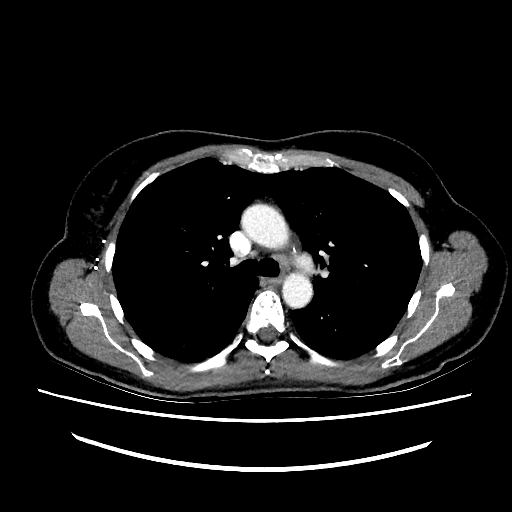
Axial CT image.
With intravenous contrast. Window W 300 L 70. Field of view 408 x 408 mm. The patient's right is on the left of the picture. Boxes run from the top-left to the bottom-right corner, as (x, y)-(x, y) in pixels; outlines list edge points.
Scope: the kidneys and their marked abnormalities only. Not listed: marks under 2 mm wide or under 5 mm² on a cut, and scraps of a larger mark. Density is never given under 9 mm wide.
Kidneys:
The slice lies above the level of the kidneys, by about 17 cm; no kidney tissue is cut.